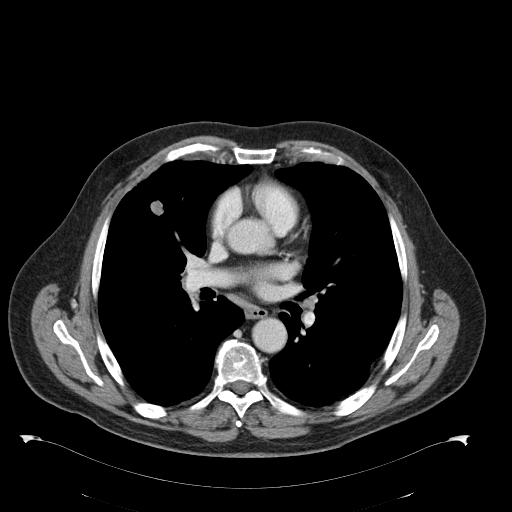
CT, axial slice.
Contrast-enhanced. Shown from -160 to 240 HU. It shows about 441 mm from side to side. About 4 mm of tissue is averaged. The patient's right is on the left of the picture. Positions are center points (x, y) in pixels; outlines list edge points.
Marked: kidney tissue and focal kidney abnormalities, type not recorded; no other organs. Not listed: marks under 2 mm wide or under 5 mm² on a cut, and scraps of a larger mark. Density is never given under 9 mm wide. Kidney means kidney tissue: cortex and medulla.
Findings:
No kidney is on this slice, which lies about 11 cm above the level of the kidneys.